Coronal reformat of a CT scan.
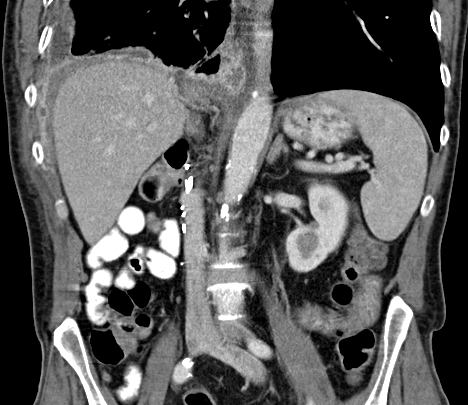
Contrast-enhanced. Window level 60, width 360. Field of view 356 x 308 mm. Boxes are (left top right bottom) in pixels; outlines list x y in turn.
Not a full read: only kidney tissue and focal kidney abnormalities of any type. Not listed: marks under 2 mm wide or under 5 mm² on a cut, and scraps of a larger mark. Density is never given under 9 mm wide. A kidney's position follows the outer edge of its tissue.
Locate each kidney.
No right kidney on this image. Left kidney tissue: (284 180 350 275).
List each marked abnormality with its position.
None to list on this cut.